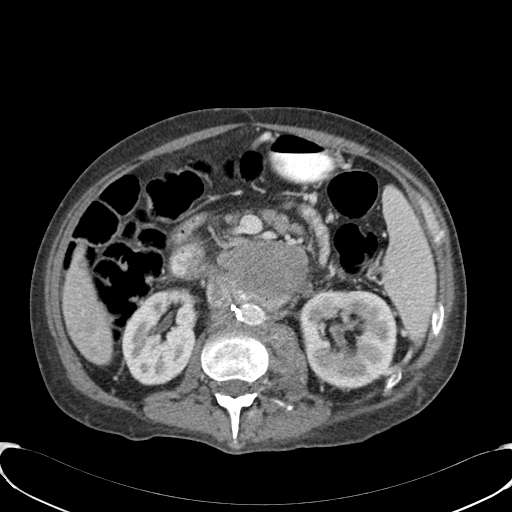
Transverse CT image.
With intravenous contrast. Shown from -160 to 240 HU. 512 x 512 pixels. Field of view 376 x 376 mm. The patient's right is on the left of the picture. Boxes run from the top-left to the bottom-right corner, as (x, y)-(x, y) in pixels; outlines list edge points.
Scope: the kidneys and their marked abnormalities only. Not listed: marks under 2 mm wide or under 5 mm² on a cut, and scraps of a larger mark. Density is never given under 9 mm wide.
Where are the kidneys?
Right kidney tissue: (121, 289)-(197, 386), cut through its mid portion. Left kidney (299, 289)-(397, 388).
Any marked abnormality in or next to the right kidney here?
No. No focal abnormality is marked in the right kidney on this image.
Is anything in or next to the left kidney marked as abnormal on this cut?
No. No focal abnormality is marked in the left kidney on this image.